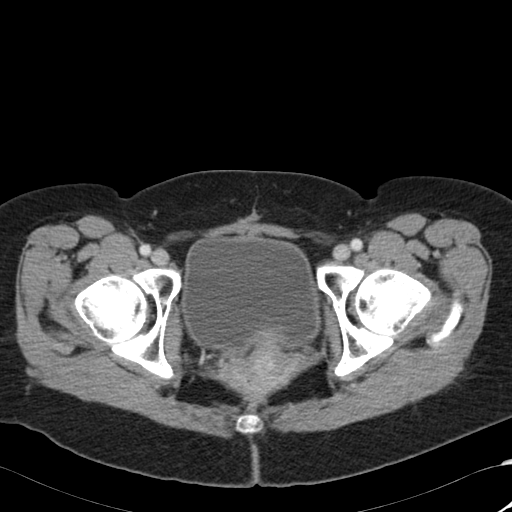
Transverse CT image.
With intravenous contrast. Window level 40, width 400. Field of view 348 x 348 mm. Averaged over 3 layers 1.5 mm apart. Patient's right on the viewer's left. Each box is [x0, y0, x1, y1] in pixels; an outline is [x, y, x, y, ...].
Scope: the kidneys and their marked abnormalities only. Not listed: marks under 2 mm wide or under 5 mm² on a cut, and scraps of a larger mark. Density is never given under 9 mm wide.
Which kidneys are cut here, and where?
No kidney is on this slice, which lies roughly 14 cm below the level of the kidneys.
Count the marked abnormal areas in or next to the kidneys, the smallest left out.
None.